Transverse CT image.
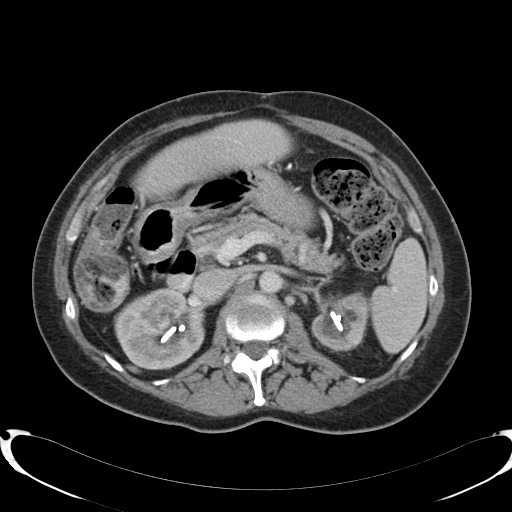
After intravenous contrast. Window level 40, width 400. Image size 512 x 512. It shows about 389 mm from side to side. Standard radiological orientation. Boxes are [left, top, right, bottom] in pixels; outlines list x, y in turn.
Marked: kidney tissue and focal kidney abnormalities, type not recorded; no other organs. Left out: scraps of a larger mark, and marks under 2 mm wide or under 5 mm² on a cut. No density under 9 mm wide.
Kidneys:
Right kidney tissue: outline [161, 289, 172, 289, 180, 292, 186, 300, 186, 308, 184, 307, 175, 313, 163, 314, 161, 316, 159, 319, 160, 320, 169, 320, 165, 324, 168, 327, 165, 327, 163, 331, 154, 331, 152, 333, 151, 337, 155, 344, 163, 347, 168, 346, 189, 332, 196, 323, 202, 326, 204, 336, 200, 347, 191, 358, 185, 362, 166, 370, 149, 370, 137, 365, 129, 358, 117, 337, 116, 319, 120, 312, 133, 300]; the slice crosses its interpolar region. Left kidney tissue: outline [352, 295, 359, 295, 366, 299, 368, 315, 367, 327, 362, 341, 353, 350, 334, 351, 332, 348, 322, 343, 314, 335, 312, 336, 312, 322, 314, 318, 315, 319, 319, 315, 324, 314, 326, 319, 323, 323, 323, 331, 326, 334, 333, 337, 342, 337, 347, 334, 350, 330, 350, 321, 353, 321, 355, 319, 355, 313, 343, 310, 339, 307, 338, 302, 343, 298].
No abnormality is recorded in either kidney on this cut.